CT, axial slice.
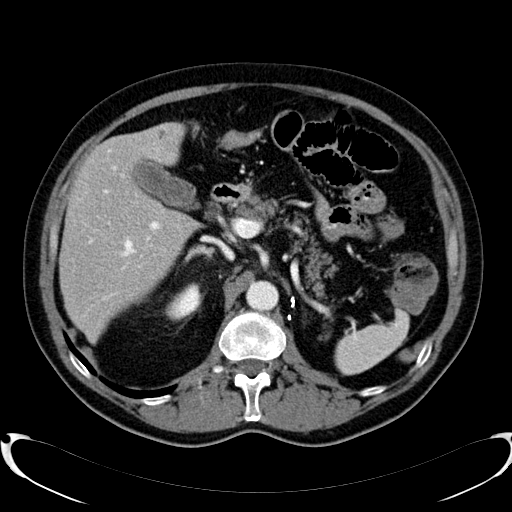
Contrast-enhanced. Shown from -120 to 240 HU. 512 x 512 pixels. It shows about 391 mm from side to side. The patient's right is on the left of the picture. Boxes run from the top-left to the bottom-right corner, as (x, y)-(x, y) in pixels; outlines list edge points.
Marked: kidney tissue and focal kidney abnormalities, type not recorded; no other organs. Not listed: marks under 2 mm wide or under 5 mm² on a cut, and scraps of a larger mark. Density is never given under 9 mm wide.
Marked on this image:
Right kidney (164, 285)-(202, 320); the slice crosses its upper third. No left kidney on this image.
No lesion is recorded in the right kidney on this cut.